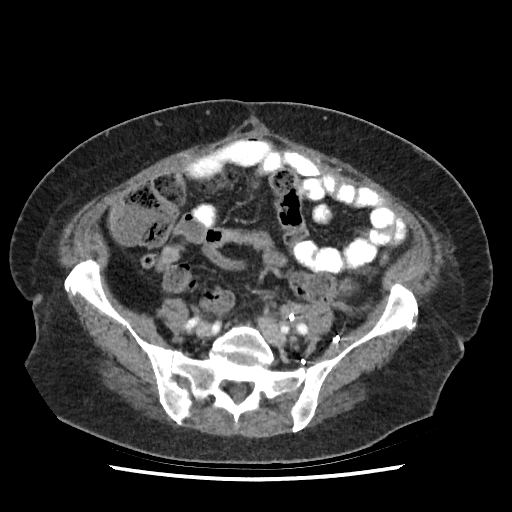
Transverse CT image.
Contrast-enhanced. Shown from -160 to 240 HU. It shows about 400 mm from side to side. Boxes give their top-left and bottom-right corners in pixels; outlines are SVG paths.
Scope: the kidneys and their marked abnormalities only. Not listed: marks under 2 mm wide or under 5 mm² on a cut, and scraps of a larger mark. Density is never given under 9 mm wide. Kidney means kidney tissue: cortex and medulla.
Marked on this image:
The slice lies below the level of the kidneys, by about 5 cm; no kidney tissue is cut.